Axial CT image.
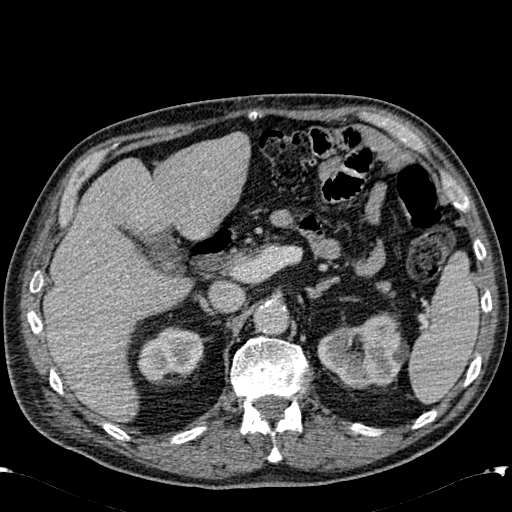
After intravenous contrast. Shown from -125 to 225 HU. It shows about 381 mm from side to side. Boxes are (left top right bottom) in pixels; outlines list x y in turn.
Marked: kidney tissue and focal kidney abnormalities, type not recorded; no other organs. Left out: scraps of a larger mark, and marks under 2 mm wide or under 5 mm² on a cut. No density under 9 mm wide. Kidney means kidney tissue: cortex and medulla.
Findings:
Right kidney tissue: (135 326 206 384); the slice crosses its upper pole. Left kidney tissue: outline (384 315 391 316 395 320 398 325 400 339 406 343 409 348 407 351 406 346 401 345 396 350 394 354 394 358 399 363 405 360 406 362 400 367 396 376 387 385 369 384 366 386 348 386 336 374 322 364 319 358 318 349 320 342 325 337 334 332 345 330 345 328 359 328 370 319 376 316), cut through its upper pole.
- 14 x 9 mm abnormality of the left kidney, lateral part, at (393 344 408 364); mean about 15 HU, near water density.
No focal abnormality is marked in the right kidney on this image.